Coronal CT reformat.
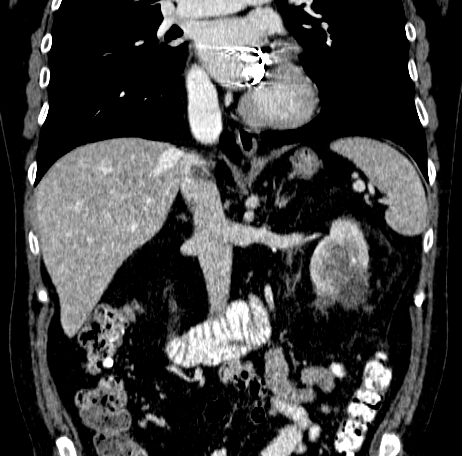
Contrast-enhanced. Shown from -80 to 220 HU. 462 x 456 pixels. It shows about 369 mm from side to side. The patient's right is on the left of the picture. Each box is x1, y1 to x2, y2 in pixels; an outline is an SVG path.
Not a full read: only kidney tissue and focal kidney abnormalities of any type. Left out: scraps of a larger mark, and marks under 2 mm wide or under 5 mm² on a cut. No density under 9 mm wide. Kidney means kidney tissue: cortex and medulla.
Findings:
The right kidney is not seen on this cut. Left kidney tissue: outline M336 220L354 222L362 231L368 248L369 263L367 267L363 263H353L351 261H336L333 265L338 268L341 276L332 277L336 282L335 289L321 291L314 295L313 281L310 270L311 258L319 242L329 234L331 225Z.
Lesion of the left kidney, lateral part, 5.0 x 3.9 cm, outline M335 261H353L355 263H364L368 267L367 291L369 295L356 308H350L348 310L341 304H334L332 306H318L314 298V295L320 291L335 288V284L337 283L333 280L332 276L341 275L337 268L333 266Z.